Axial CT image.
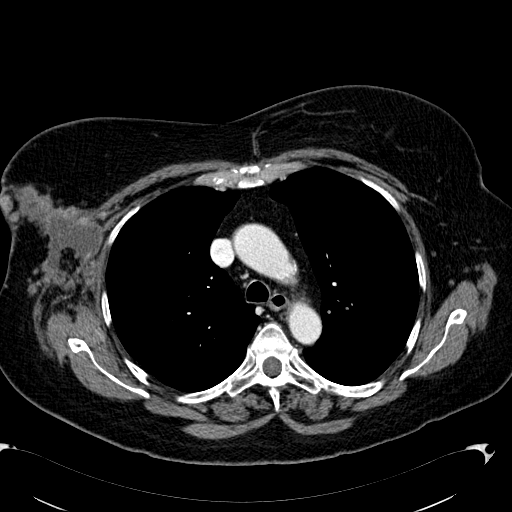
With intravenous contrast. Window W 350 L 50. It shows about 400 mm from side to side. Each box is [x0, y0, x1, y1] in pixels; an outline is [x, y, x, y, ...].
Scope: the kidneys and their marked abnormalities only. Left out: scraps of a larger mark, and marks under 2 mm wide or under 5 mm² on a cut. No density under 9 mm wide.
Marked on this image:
This slice is roughly 17 cm above the level of the kidneys and shows no kidney.